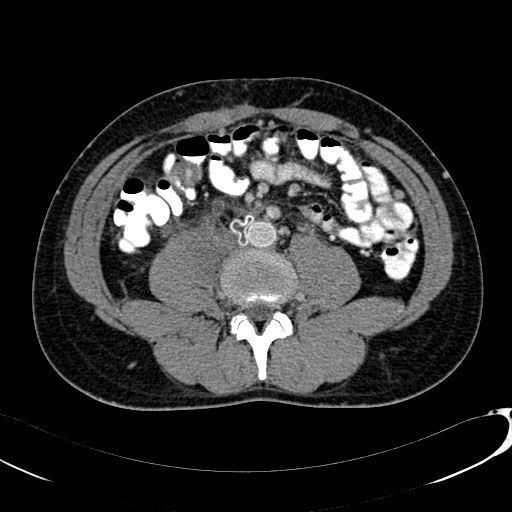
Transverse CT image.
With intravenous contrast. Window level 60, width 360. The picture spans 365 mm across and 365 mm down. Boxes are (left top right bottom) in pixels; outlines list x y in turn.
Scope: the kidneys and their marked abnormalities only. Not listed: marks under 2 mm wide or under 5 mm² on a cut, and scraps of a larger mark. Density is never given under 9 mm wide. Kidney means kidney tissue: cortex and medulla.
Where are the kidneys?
This slice is less than 3 cm below the level of the kidneys and shows no kidney.
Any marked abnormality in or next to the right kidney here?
No.
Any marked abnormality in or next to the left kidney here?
No.